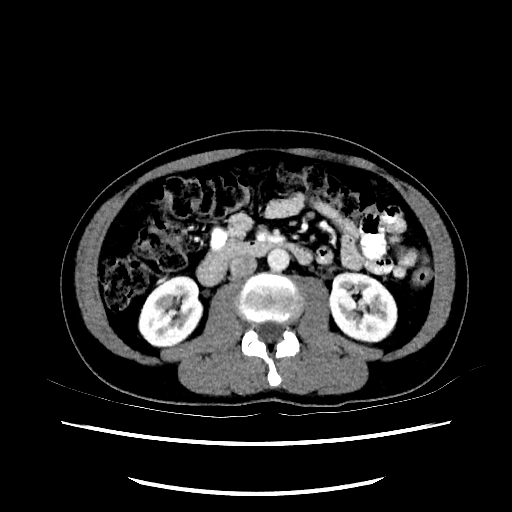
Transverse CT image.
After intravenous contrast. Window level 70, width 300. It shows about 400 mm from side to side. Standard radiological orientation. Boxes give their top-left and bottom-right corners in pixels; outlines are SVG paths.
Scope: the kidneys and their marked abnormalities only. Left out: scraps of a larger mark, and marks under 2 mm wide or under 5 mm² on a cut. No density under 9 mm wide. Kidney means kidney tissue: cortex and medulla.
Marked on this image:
The right renal parenchyma is at x1=138 y1=275 x2=205 y2=348. Left kidney x1=328 y1=270 x2=399 y2=344.
No lesion is recorded in either kidney on this cut.